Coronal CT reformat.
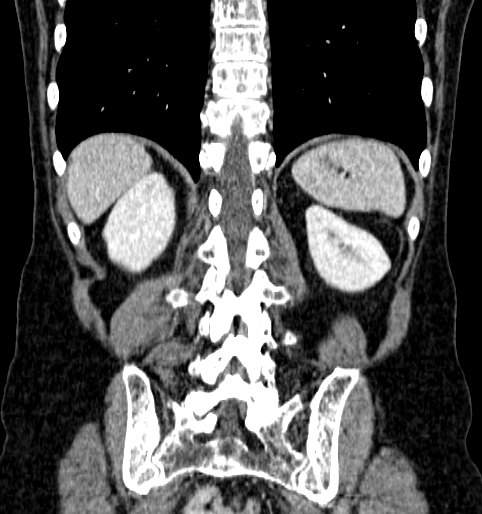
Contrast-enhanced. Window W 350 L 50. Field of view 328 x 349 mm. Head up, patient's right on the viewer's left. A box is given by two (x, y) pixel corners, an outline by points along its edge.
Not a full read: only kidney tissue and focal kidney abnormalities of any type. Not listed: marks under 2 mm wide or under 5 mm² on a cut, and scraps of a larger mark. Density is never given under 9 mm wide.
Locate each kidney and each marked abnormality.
Right kidney tissue: outline (151, 172) (159, 172) (162, 174) (169, 184) (170, 189) (174, 193) (176, 227) (172, 233) (171, 242) (166, 246) (165, 249) (159, 255) (157, 260) (148, 267) (144, 267) (139, 271) (128, 271) (126, 269) (122, 269) (122, 267) (118, 263) (112, 260) (109, 248) (104, 238) (105, 225) (109, 212) (122, 196) (146, 174) (149, 174). Left kidney tissue: outline (312, 203) (322, 205) (345, 221) (351, 223) (356, 227) (360, 227) (366, 230) (377, 238) (377, 240) (388, 256) (390, 265) (390, 269) (377, 282) (373, 285) (370, 285) (366, 289) (362, 289) (360, 291) (340, 291) (324, 278) (314, 263) (309, 243) (306, 214).
No abnormality is recorded in either kidney on this cut.